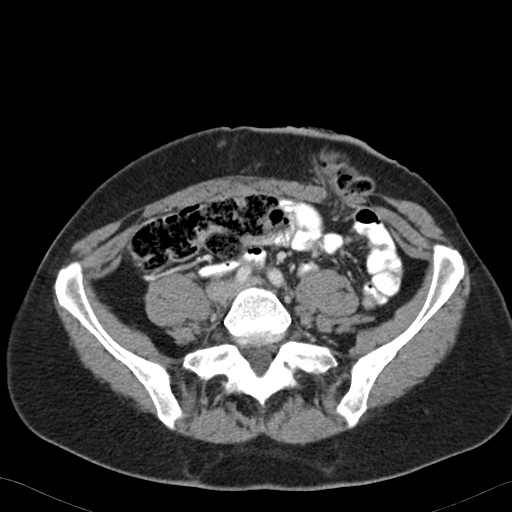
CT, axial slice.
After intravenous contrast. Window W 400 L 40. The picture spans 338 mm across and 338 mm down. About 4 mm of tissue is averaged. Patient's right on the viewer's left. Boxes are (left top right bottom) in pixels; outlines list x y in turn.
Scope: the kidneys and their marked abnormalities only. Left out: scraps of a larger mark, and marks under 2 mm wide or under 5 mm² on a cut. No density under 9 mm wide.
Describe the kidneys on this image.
No kidney is on this slice, which lies roughly 4 cm below the level of the kidneys.